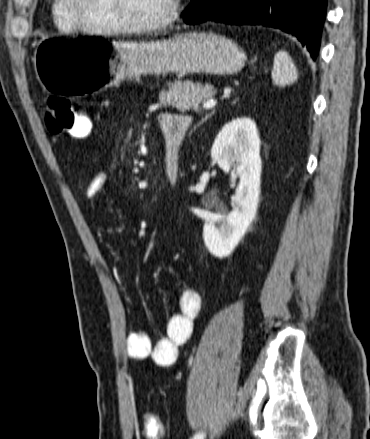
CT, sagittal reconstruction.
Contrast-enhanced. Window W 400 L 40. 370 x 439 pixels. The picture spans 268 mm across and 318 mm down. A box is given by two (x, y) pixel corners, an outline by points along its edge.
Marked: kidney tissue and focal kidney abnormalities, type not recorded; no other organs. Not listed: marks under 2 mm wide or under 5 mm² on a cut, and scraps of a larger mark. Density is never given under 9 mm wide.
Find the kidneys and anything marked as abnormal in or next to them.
Left kidney tissue: outline (241, 116) (250, 118) (256, 124) (257, 131) (259, 133) (260, 160) (262, 162) (262, 173) (260, 175) (259, 202) (257, 204) (256, 215) (253, 219) (252, 224) (246, 231) (233, 252) (226, 257) (217, 257) (210, 253) (205, 246) (204, 226) (205, 224) (216, 224) (219, 227) (224, 220) (224, 217) (233, 208) (233, 197) (238, 187) (238, 177) (235, 173) (231, 178) (230, 173) (225, 170) (234, 170) (236, 168) (235, 168) (221, 168) (217, 166) (213, 163) (210, 155) (213, 143) (216, 140) (216, 137) (219, 132) (229, 122) (232, 120) (236, 120).
No abnormality is recorded in the left kidney on this cut.